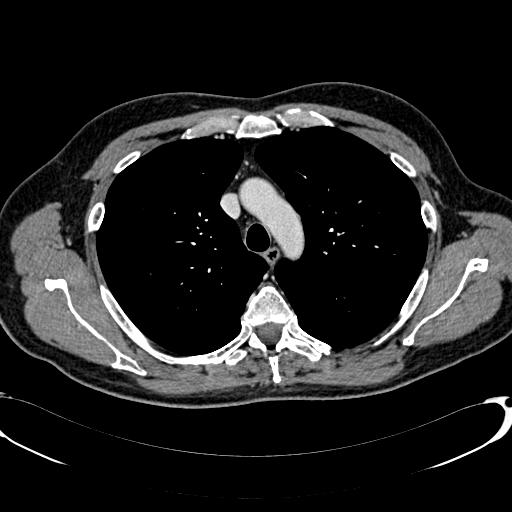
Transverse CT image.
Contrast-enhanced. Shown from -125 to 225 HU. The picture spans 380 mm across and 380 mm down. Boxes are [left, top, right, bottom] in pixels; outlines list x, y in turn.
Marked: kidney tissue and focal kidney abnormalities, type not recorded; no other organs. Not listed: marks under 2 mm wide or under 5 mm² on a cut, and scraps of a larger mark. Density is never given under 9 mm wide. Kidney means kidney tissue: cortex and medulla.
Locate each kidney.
This slice is roughly 18 cm above the level of the kidneys and shows no kidney.
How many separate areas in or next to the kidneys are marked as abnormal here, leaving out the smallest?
None.